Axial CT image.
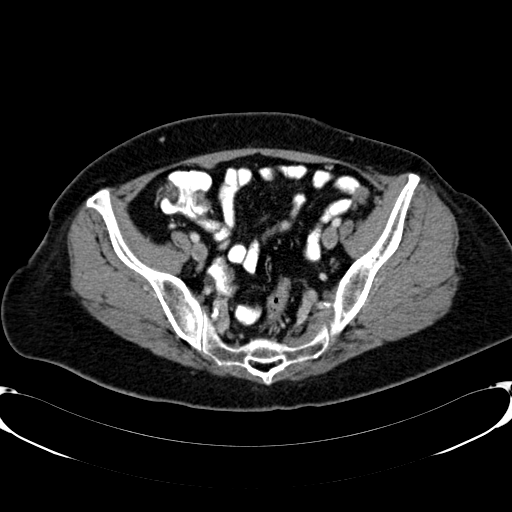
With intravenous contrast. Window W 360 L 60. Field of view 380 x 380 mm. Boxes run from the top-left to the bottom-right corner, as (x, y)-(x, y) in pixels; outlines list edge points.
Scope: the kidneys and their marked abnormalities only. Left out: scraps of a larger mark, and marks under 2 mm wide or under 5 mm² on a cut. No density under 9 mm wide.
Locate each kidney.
The slice lies below the level of the kidney, by roughly 9 cm; no kidney tissue is cut.
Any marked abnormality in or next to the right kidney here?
No.
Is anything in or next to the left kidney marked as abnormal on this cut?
No.